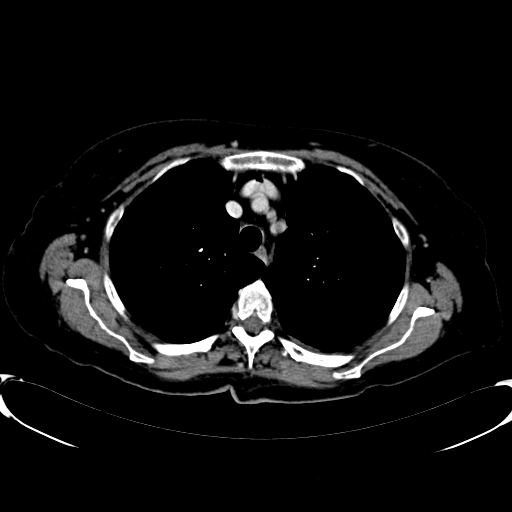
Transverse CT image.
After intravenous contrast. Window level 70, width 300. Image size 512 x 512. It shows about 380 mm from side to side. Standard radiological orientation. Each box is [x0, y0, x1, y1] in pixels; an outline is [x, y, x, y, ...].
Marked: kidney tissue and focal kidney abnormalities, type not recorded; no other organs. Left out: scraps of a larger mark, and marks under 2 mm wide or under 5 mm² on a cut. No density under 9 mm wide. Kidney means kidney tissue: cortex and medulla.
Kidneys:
No kidney is on this slice, which lies roughly 24 cm above the level of the kidney.